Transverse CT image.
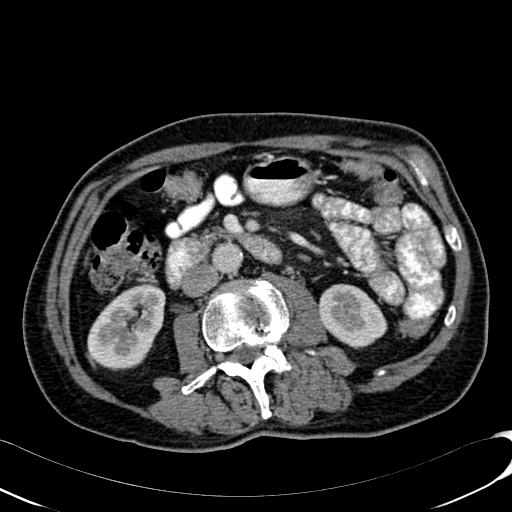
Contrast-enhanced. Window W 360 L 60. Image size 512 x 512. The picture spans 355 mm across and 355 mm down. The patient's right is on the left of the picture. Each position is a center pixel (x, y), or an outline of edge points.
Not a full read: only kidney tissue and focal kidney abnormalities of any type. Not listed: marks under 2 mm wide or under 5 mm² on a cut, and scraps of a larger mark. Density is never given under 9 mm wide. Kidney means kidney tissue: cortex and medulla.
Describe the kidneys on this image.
Right kidney tissue: outline (138, 286) (155, 287) (164, 294) (165, 303) (163, 324) (157, 329) (154, 341) (148, 352) (135, 366) (130, 368) (120, 368) (109, 367) (100, 364) (94, 359) (91, 354) (90, 355) (89, 352) (88, 337) (90, 329) (93, 323) (109, 305) (122, 294). Left kidney tissue: outline (339, 284) (352, 285) (362, 290) (378, 308) (383, 318) (385, 329) (383, 334) (372, 343) (365, 346) (352, 346) (344, 343) (328, 329) (324, 322) (320, 311) (320, 299) (327, 289) (331, 286), cut through its lower third.
No abnormality is recorded in either kidney on this cut.